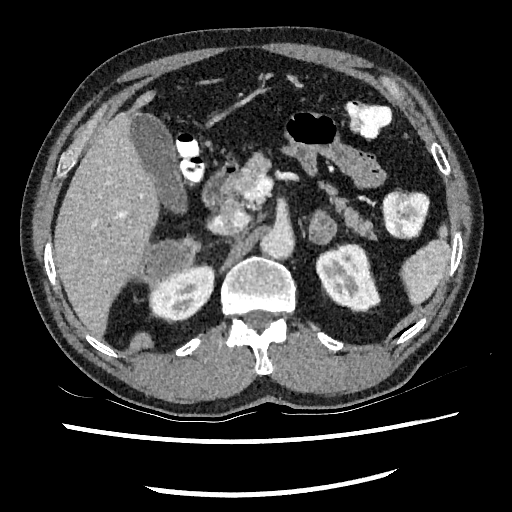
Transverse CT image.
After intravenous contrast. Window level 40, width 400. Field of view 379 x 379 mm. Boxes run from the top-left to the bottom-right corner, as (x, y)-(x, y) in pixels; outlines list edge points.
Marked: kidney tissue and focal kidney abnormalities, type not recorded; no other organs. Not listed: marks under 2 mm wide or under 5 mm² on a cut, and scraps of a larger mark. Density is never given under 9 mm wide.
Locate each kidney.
Right kidney tissue: outline (200, 266) (211, 269) (213, 273) (211, 293) (205, 303) (193, 315) (181, 320) (170, 320) (164, 317) (158, 317) (154, 315) (150, 308) (150, 294) (153, 288) (158, 283) (176, 274). The left renal parenchyma is at (314, 243)-(382, 313); the slice crosses its upper pole.
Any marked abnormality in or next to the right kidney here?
Yes. 52 x 27 mm mass next to the right kidney, outline (186, 239) (193, 239) (196, 243) (201, 246) (199, 253) (195, 257) (195, 261) (192, 266) (160, 283) (145, 282) (138, 279) (137, 277) (140, 266) (150, 247) (162, 242) (181, 242); probably adrenal; average density 45 HU, lower than the kidney tissue beside it (about 180 HU).
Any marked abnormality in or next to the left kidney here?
No. No focal abnormality is marked in the left kidney on this image.